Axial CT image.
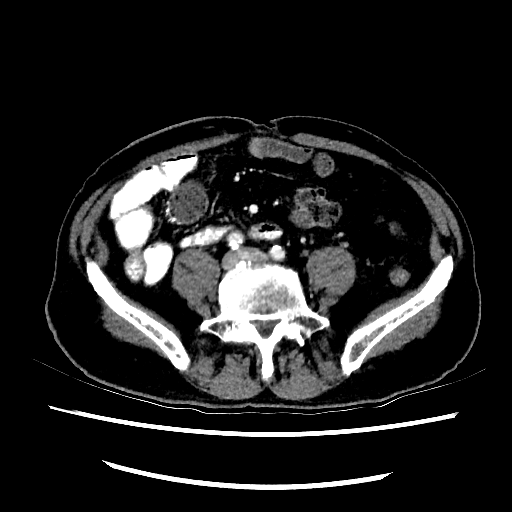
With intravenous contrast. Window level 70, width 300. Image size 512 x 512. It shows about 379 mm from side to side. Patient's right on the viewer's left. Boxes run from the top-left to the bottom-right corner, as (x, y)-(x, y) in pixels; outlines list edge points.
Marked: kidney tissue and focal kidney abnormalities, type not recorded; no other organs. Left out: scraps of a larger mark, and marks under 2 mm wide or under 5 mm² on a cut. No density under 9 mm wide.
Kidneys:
The slice lies below the level of the kidneys, by roughly 5 cm; no kidney tissue is cut.